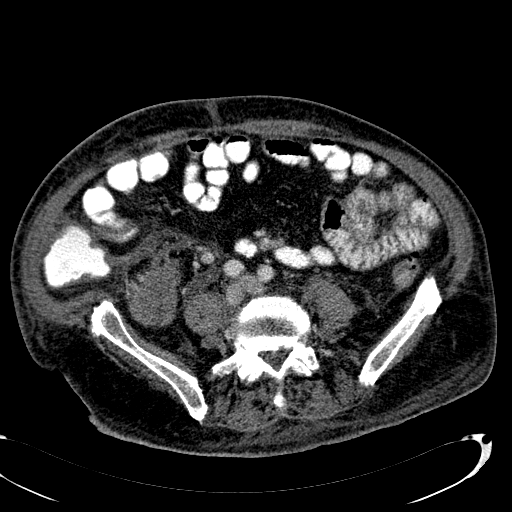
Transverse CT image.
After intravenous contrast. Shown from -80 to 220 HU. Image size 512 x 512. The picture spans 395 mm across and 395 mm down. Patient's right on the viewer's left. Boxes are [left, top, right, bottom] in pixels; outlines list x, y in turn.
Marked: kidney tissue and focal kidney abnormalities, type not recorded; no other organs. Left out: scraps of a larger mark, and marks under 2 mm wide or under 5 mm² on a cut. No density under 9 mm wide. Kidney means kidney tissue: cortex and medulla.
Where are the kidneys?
Right kidney tissue: outline [159, 254, 168, 254, 172, 257, 174, 262, 162, 267, 151, 269, 144, 278, 144, 281, 142, 285, 134, 294, 132, 299, 128, 301, 128, 291, 135, 278, 145, 268, 149, 261, 153, 257]. No left kidney on this image.
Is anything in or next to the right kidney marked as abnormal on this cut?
Yes. Focal abnormality of the right kidney, 55 mm, outline [171, 262, 174, 262, 179, 269, 179, 285, 176, 292, 176, 315, 174, 319, 171, 323, 165, 326, 149, 327, 138, 324, 129, 308, 129, 301, 142, 284, 144, 277, 150, 269, 161, 267]; average density 35 HU.
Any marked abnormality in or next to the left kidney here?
No.